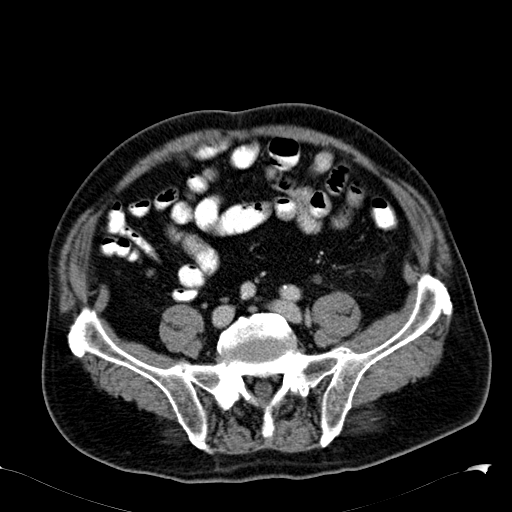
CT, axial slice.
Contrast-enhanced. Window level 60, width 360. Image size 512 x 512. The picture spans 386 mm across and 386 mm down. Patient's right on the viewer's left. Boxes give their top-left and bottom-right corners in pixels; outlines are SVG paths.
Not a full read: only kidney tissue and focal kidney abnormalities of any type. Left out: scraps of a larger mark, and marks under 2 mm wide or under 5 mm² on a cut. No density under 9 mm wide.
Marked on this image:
This slice is about 3 cm below the level of the kidney and shows no kidney.